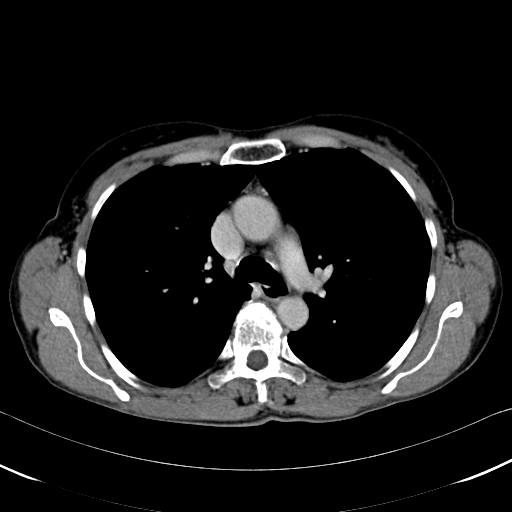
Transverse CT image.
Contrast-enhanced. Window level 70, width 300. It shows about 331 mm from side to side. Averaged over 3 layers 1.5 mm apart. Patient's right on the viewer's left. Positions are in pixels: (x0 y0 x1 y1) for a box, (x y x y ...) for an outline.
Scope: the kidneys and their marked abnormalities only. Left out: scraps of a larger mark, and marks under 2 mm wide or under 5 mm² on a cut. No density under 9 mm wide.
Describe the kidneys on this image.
No kidney is on this slice, which lies about 16 cm above the level of the kidneys.